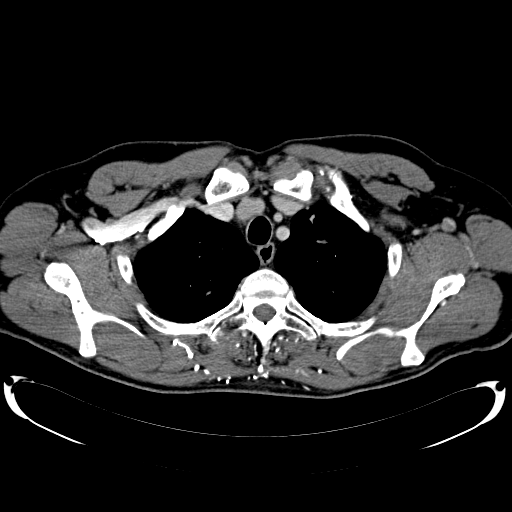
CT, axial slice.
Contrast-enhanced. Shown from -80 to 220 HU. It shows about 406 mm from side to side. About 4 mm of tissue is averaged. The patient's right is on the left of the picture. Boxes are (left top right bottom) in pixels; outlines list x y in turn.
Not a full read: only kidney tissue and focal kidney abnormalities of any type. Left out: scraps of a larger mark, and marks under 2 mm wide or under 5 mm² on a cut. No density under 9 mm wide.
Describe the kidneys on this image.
No kidney is on this slice, which lies about 26 cm above the level of the kidneys.